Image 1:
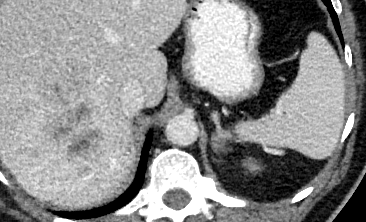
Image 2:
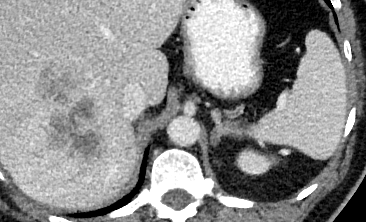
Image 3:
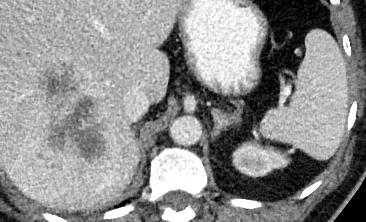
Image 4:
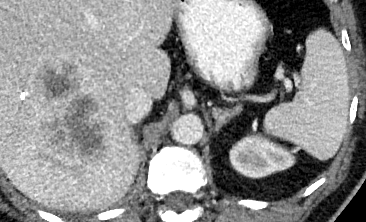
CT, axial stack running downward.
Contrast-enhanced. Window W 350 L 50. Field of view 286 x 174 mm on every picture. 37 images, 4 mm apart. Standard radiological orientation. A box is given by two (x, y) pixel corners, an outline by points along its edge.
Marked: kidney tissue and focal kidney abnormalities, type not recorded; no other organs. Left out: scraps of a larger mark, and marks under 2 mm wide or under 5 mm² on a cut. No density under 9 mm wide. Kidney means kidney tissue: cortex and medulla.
Left kidney: first seen on image 2. On image 3, left kidney (231, 142)-(289, 178). Images 1 to 4: no abnormality recorded.
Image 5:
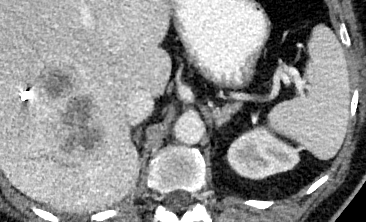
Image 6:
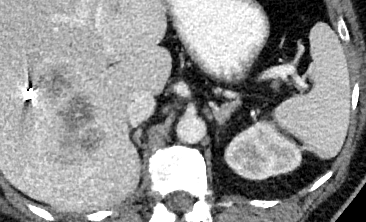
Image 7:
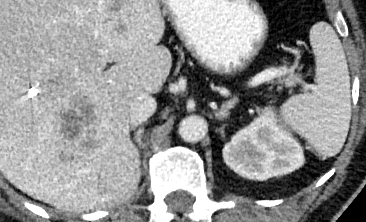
Image 6: left kidney (224, 122)-(301, 182). Images 5 to 7: no abnormality recorded.
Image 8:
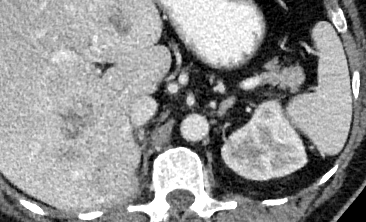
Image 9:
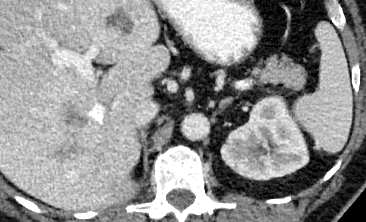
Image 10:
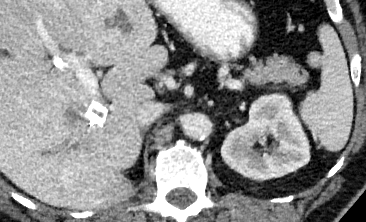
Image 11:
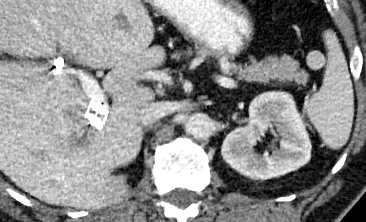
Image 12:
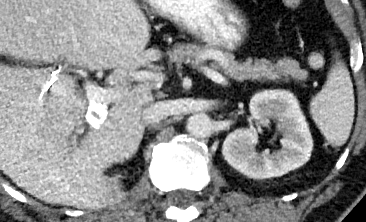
Image 9: left kidney (219, 95)-(310, 182). Images 8 to 12: no abnormality recorded.
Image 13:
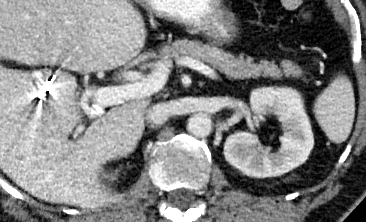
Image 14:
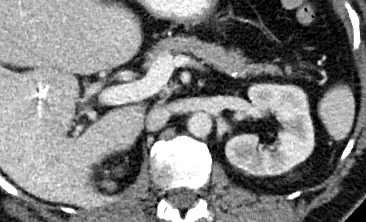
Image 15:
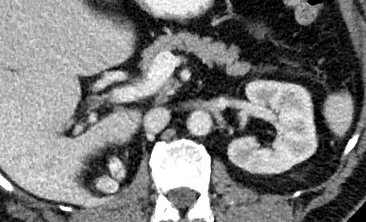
Image 13: left kidney (222, 86)-(315, 179). Images 13 to 15: no abnormality recorded.
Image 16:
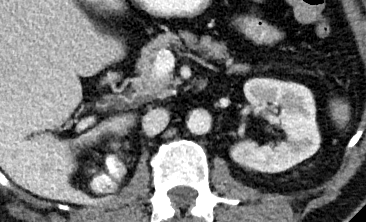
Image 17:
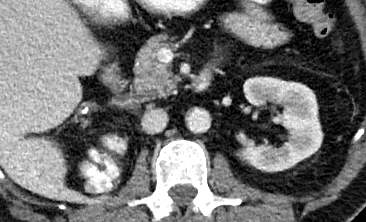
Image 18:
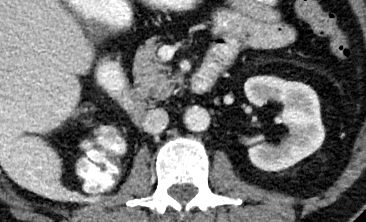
On image 18, left kidney (244, 74)-(326, 172). No abnormality is marked on images 16 to 18.
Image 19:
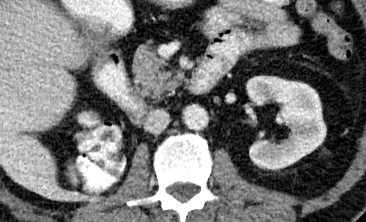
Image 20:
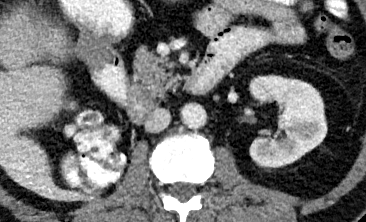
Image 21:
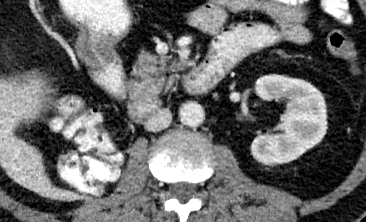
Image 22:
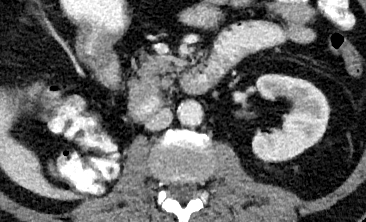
On image 19, left kidney (247, 74)-(327, 172). Images 19 to 22: no abnormality recorded.
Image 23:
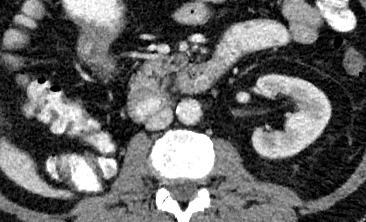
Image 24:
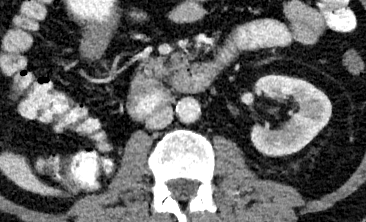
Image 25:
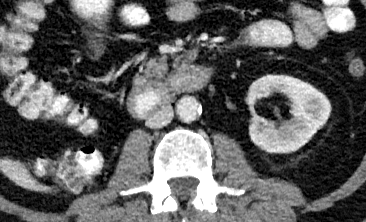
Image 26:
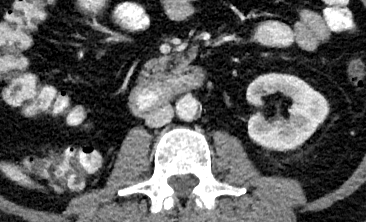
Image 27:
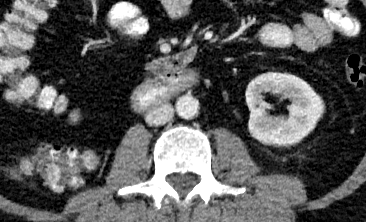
Image 26: left kidney (246, 73)-(330, 151). No abnormality is marked on images 23 to 27.
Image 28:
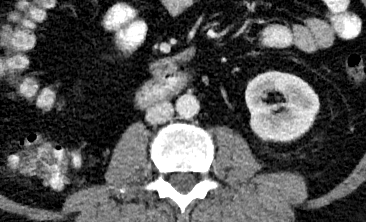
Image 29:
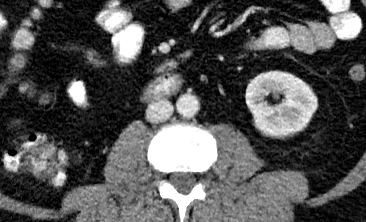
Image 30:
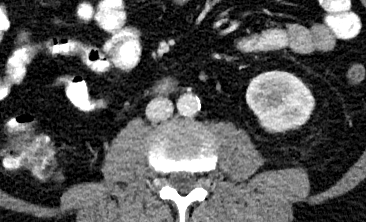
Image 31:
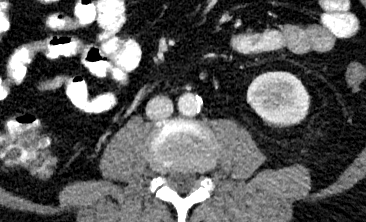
Image 31: left kidney (246, 69)-(312, 126). No abnormality is marked on images 28 to 31.
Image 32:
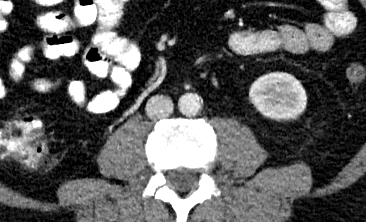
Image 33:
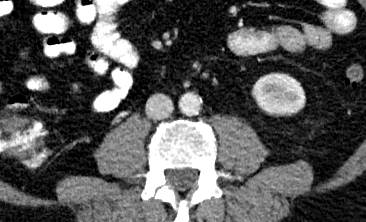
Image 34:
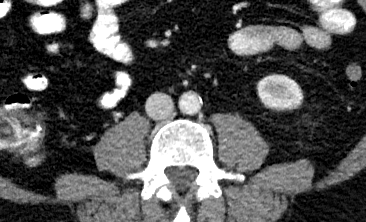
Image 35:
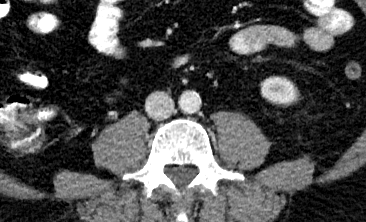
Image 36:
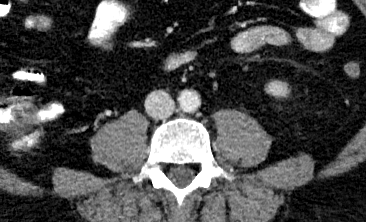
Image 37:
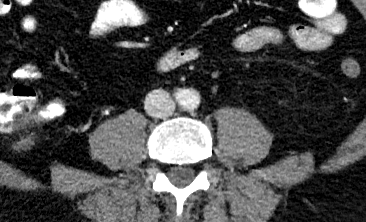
On image 33, left kidney (252, 72)-(306, 115). No abnormality is marked on images 32 to 37. Left kidney: last seen on image 36.
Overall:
The right kidney is absent.
Left kidney: about 15.5 cm long, about 280 mL of kidney tissue, no marked abnormalities.